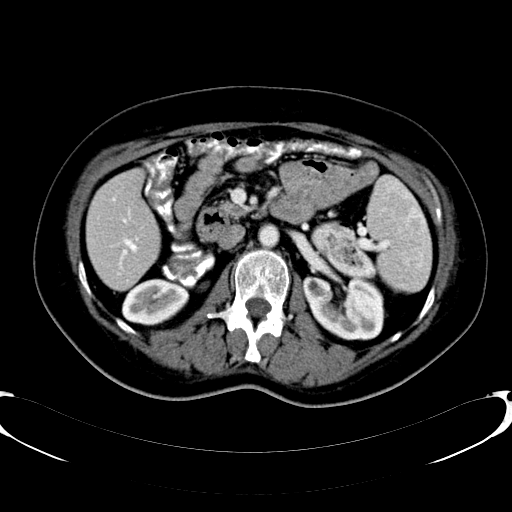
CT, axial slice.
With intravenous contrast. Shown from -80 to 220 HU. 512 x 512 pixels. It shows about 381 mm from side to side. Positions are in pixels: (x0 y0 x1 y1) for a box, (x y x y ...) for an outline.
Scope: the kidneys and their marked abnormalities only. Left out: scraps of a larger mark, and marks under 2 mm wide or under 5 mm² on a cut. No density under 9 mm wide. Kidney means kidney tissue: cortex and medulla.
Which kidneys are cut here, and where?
The right renal parenchyma is at (120 277 190 327), cut through its lower pole. The left renal parenchyma is at (302 275 385 342).
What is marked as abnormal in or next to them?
No focal abnormality is marked in either kidney on this image.